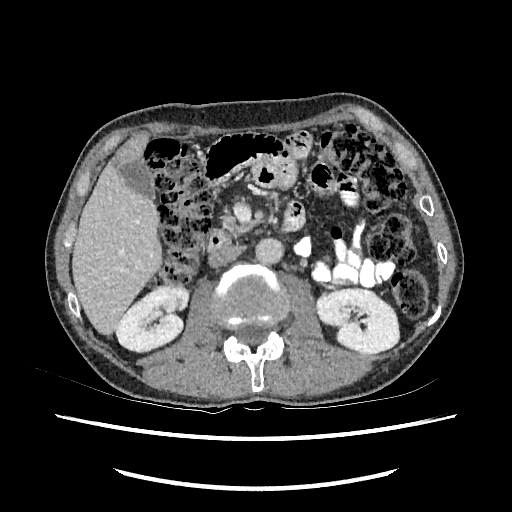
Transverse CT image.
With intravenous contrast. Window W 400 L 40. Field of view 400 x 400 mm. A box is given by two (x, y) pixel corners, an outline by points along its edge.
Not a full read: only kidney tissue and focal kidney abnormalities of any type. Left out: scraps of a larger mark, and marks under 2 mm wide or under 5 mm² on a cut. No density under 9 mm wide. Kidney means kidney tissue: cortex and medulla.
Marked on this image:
The right renal parenchyma is at (114, 284)-(191, 354). Left kidney tissue: (315, 286)-(400, 355).
No focal abnormality is recorded in either kidney on this cut.